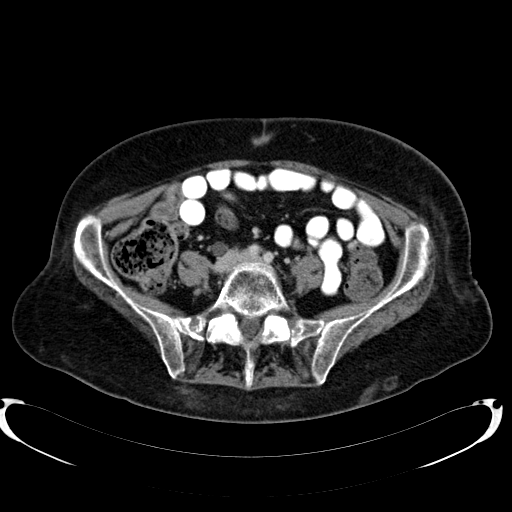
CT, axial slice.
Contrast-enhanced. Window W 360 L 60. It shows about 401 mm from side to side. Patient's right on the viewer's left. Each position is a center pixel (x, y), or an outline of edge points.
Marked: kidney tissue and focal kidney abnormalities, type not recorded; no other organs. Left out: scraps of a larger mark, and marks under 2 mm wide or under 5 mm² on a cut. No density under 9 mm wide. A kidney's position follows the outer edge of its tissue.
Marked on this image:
This slice is roughly 3 cm below the level of the kidneys and shows no kidney.